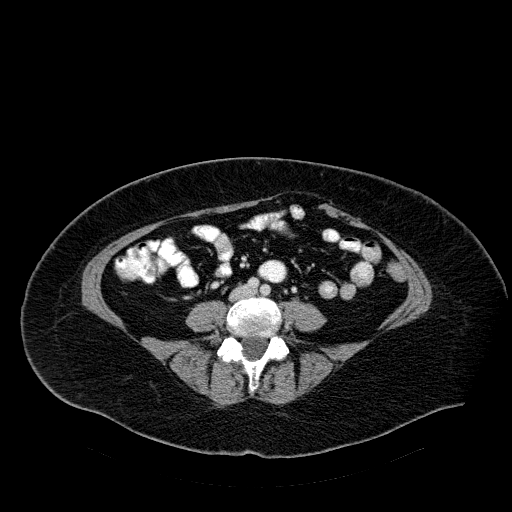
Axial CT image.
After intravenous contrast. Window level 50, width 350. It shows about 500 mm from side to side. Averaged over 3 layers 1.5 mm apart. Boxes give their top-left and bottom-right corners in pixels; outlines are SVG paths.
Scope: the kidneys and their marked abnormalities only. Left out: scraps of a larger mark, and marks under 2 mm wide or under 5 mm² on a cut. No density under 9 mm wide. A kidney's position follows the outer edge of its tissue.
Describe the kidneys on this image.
This slice is roughly 4 cm below the level of the kidneys and shows no kidney.